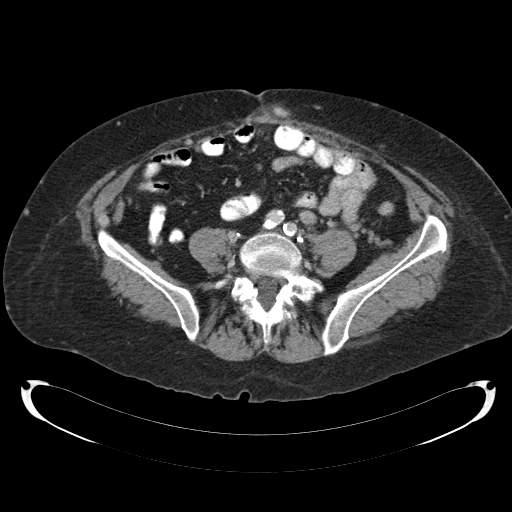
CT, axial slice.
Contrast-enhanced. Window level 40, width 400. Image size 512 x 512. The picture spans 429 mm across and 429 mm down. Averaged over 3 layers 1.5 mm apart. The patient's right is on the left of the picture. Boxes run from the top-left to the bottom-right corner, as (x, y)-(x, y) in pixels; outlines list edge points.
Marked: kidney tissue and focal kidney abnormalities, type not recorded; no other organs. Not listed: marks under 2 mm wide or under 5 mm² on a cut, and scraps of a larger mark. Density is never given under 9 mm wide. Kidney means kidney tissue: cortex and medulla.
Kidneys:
No kidney is on this slice, which lies roughly 5 cm below the level of the kidney.